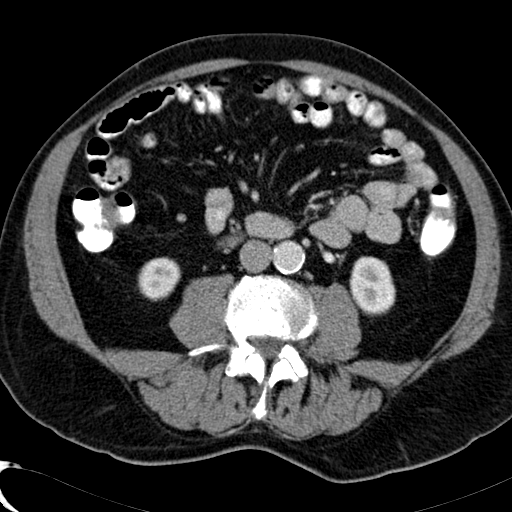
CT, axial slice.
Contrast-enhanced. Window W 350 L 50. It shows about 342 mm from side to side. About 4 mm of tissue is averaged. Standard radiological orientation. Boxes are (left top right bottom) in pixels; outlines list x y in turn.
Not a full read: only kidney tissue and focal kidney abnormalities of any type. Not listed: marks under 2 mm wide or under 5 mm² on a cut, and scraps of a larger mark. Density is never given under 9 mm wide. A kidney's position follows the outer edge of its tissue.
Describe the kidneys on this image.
Right kidney tissue: (137 255 182 303); the slice crosses its lower third. Left kidney tissue: (348 254 397 316), at the level of its lower third.
No focal abnormality is marked in either kidney on this image.